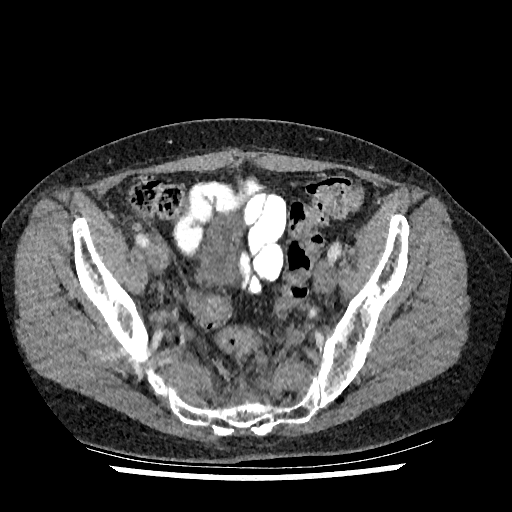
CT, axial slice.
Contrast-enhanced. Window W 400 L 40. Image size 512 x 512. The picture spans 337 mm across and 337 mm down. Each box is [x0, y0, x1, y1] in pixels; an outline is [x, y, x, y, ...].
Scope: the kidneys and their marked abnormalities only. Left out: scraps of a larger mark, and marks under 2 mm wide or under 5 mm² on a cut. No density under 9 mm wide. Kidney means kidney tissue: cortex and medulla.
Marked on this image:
This slice is roughly 12 cm below the level of the kidneys and shows no kidney.